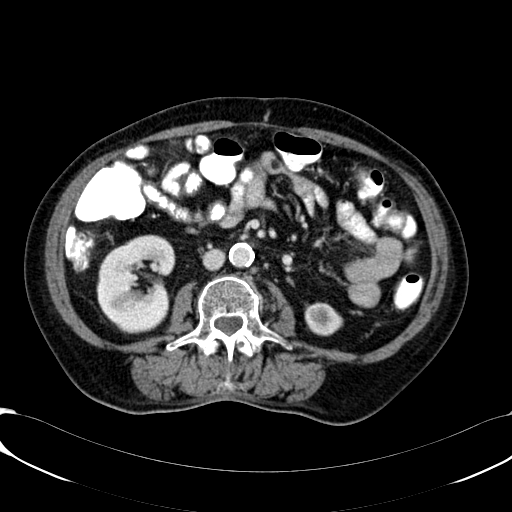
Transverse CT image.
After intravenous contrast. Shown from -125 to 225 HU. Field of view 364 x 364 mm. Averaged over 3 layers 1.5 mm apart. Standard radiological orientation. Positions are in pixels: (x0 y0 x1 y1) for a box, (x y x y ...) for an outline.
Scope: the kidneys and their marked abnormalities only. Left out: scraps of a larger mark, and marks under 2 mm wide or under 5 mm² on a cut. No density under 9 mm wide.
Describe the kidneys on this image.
Right kidney (95 233 176 333); the slice crosses its mid portion. Left kidney tissue: (304 301 344 337); the slice crosses its lower pole.
No focal abnormality is marked in either kidney on this image.